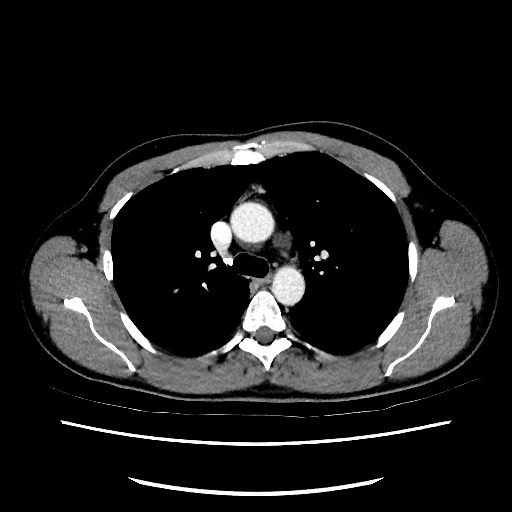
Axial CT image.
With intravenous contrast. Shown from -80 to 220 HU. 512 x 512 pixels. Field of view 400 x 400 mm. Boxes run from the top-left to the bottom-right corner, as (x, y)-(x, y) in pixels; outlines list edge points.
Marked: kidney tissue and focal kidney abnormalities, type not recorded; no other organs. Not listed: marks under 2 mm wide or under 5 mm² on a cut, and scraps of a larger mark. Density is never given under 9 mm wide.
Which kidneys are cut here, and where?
The slice lies above the level of the kidneys, by about 20 cm; no kidney tissue is cut.
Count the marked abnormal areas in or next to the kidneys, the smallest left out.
None.